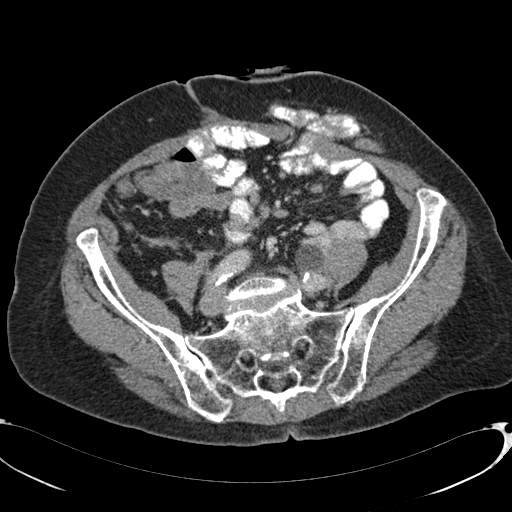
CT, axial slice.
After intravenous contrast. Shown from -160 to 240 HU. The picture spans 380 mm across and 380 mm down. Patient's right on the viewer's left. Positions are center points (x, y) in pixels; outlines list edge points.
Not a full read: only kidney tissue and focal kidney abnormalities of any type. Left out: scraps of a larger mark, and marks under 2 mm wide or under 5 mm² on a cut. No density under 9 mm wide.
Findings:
The slice lies below the level of the kidneys, by about 4 cm; no kidney tissue is cut.